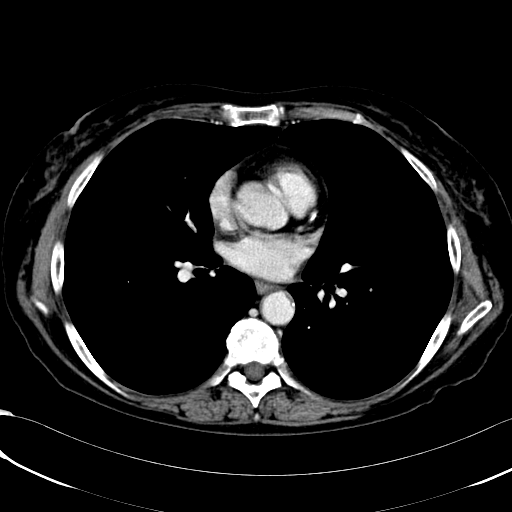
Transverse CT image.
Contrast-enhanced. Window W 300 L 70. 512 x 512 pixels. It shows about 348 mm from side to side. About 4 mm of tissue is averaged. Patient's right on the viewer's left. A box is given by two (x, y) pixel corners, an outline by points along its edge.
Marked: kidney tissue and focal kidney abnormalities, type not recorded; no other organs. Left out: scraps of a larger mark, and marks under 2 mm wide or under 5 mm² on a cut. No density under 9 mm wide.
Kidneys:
The slice lies above the level of the kidneys, by about 12 cm; no kidney tissue is cut.